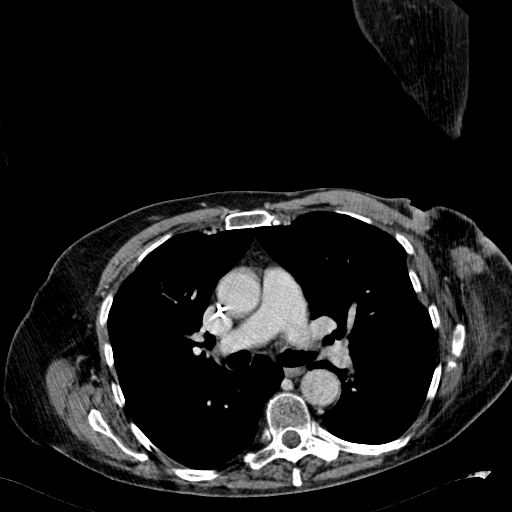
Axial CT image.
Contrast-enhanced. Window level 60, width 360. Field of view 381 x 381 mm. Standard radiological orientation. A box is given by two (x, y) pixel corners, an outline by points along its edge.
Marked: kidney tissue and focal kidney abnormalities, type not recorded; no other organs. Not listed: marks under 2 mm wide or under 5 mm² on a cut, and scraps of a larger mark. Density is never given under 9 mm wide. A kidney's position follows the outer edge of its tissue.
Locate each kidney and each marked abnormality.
The slice lies above the level of the kidneys, by roughly 12 cm; no kidney tissue is cut.